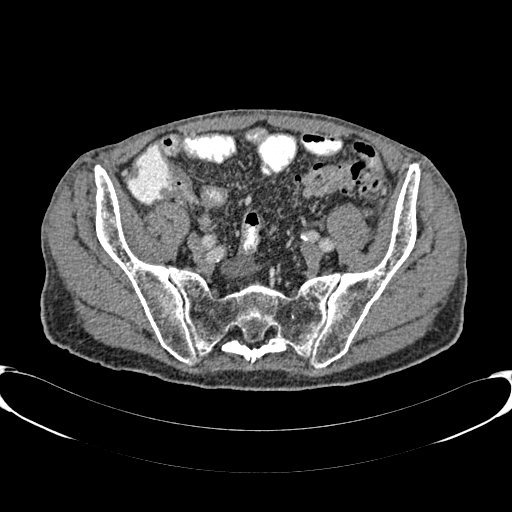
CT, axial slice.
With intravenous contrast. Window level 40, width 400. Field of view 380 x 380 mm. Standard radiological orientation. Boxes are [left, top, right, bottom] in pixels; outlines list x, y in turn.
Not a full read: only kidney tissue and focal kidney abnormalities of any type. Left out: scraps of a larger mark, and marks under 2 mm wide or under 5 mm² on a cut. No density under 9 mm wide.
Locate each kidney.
No kidney is on this slice, which lies roughly 12 cm below the level of the kidneys.
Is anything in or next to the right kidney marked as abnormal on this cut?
No.
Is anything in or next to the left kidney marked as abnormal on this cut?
No.